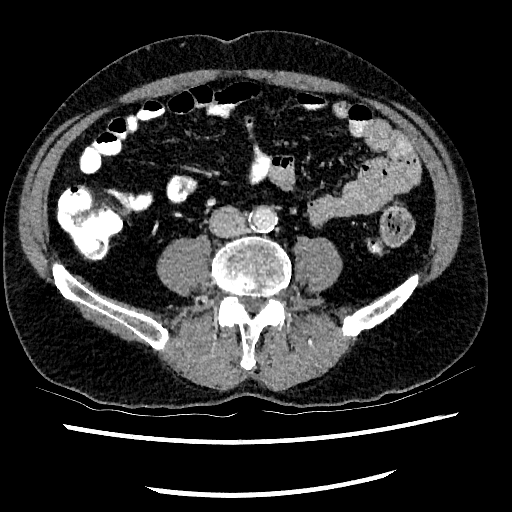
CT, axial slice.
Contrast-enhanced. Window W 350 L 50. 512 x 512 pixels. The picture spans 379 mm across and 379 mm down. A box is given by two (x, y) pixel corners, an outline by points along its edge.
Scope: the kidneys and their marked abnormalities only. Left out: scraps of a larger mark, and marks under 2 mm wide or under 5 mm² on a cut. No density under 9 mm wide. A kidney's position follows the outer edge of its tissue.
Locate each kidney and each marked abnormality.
The slice lies below the level of the kidneys, by roughly 4 cm; no kidney tissue is cut.